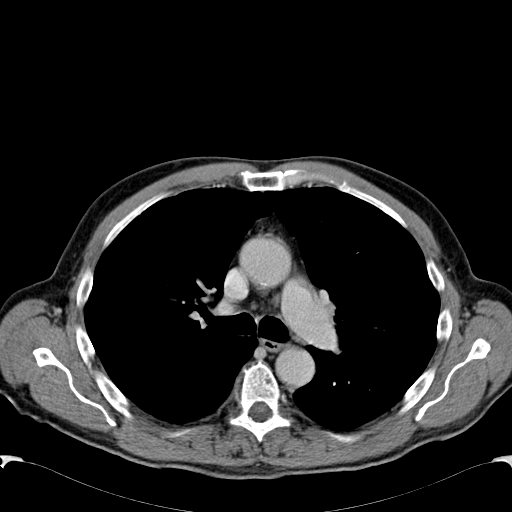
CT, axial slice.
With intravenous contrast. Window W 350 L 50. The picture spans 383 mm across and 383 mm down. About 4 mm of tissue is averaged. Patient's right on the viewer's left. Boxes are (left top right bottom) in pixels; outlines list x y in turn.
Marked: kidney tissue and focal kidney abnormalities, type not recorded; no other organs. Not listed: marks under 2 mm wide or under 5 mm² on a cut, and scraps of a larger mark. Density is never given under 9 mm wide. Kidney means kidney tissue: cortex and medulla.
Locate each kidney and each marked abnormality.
No kidney is on this slice, which lies about 15 cm above the level of the kidneys.